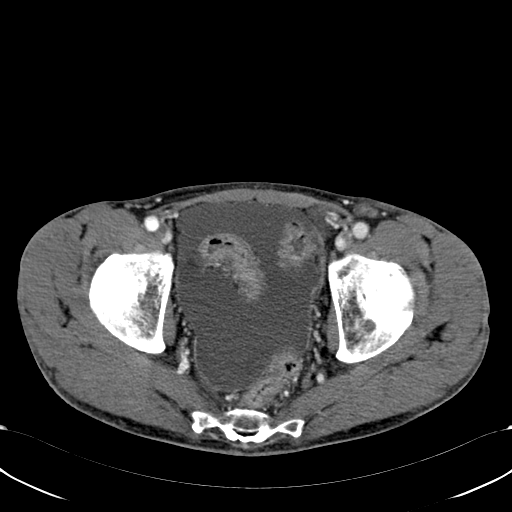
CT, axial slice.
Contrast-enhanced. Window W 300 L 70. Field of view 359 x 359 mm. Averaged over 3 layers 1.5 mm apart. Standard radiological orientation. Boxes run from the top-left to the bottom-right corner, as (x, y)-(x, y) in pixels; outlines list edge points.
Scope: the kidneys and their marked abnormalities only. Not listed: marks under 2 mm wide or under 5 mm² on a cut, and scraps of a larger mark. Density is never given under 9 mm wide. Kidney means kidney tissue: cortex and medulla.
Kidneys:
No kidney is on this slice, which lies roughly 13 cm below the level of the kidney.